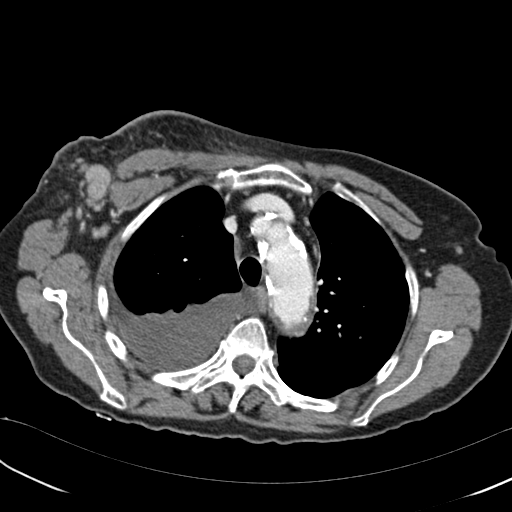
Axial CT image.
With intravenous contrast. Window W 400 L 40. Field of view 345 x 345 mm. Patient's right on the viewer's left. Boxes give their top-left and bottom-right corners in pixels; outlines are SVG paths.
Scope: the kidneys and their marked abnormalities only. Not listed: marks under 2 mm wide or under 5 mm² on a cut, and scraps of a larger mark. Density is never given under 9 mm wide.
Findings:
The slice lies above the level of the kidney, by roughly 19 cm; no kidney tissue is cut.